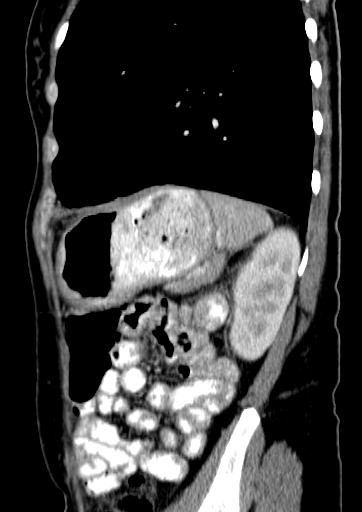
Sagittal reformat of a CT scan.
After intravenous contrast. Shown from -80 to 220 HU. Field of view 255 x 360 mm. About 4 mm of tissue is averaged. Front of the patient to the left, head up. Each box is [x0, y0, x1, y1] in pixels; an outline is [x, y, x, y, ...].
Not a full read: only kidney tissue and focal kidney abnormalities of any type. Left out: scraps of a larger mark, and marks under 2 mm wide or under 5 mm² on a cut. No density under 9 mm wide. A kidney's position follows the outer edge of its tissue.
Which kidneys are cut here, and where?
Left kidney [227, 227, 302, 363].
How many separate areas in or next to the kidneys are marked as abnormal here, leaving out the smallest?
None.
No abnormality is recorded in the left kidney on this cut.